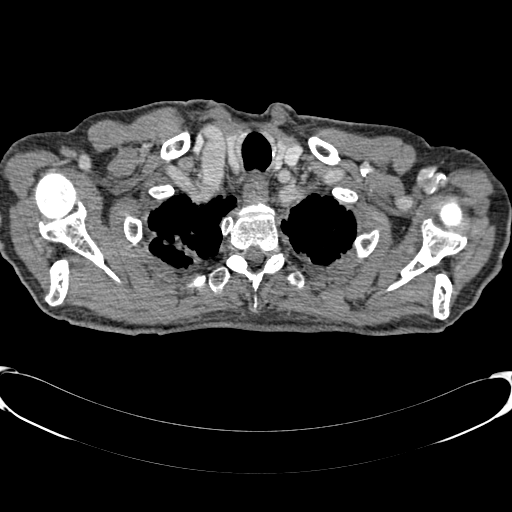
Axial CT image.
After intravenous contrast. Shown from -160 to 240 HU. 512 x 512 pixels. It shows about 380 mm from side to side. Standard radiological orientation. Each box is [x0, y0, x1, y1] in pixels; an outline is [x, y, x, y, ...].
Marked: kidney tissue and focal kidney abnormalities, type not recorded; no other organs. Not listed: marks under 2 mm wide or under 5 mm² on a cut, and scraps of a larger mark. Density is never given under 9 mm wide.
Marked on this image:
No kidney is on this slice, which lies roughly 26 cm above the level of the kidneys.